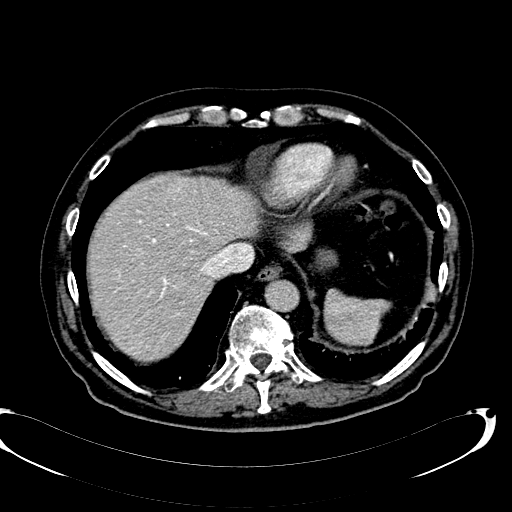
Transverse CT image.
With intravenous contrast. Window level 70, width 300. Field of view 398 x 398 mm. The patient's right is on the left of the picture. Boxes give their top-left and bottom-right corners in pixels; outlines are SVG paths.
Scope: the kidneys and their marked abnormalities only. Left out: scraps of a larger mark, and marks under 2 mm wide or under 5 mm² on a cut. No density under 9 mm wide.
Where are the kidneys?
The slice lies above the level of the kidneys, by roughly 6 cm; no kidney tissue is cut.
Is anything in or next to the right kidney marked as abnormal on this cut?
No.
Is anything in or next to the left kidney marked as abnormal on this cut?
No.